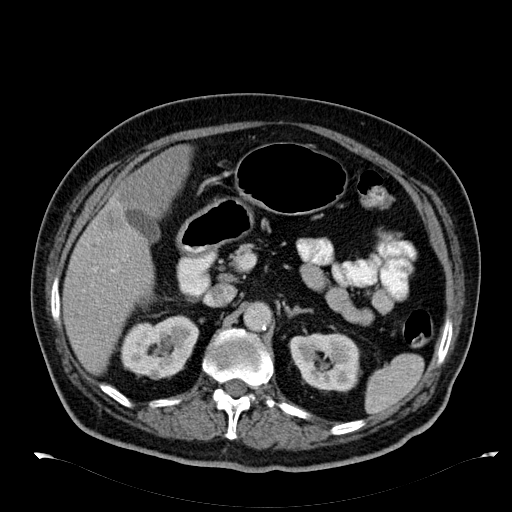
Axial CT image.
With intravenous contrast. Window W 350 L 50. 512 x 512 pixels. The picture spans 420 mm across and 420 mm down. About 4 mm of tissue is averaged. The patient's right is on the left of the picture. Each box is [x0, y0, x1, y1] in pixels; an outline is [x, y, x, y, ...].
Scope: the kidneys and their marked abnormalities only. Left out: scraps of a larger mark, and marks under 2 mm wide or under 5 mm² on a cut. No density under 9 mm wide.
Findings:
Right kidney tissue: outline [174, 317, 187, 318, 195, 325, 199, 331, 199, 336, 193, 350, 187, 361, 185, 362, 183, 368, 173, 375, 168, 376, 167, 378, 161, 378, 157, 370, 154, 371, 151, 369, 148, 372, 148, 375, 141, 375, 127, 368, 123, 361, 123, 347, 125, 340, 130, 332, 139, 325, 148, 324, 154, 326, 169, 318]. Left kidney tissue: [288, 332, 360, 393]; the slice crosses its upper pole.
| Finding and side | Description | Size on this cut | Attenuation | Position |
|---|---|---|---|---|
| abnormality, right kidney | posterior part | 11 x 9 mm | - | [147, 368, 162, 381] |
The left kidney shows no marked abnormality here.